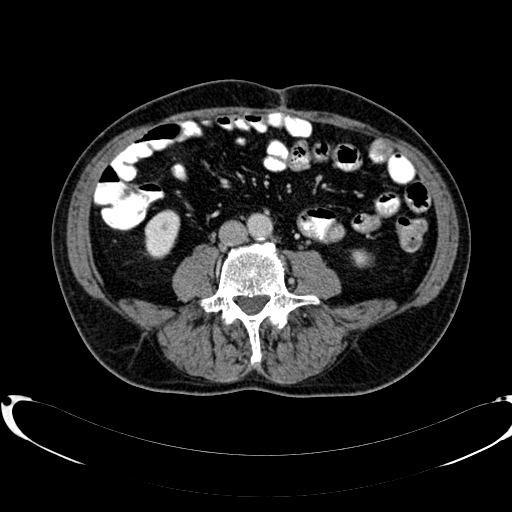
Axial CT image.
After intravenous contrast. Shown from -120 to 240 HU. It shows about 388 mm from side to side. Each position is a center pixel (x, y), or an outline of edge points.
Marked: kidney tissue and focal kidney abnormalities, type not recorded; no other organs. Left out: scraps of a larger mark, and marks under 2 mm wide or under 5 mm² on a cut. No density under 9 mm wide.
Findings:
Right kidney tissue: outline (165, 210) (173, 210) (177, 212) (179, 215) (179, 219) (181, 220) (181, 227) (179, 228) (177, 238) (174, 241) (172, 251) (169, 255) (163, 257) (162, 259) (153, 259) (149, 255) (148, 250) (146, 249) (145, 228) (153, 216) (155, 216) (158, 212), cut through its lower pole. Left kidney tissue: outline (352, 249) (364, 249) (365, 251) (367, 251) (373, 257) (372, 265) (370, 265) (368, 268) (358, 268) (356, 267) (350, 259) (350, 252), cut through its lower pole.
No abnormality is recorded in the left kidney on this cut.